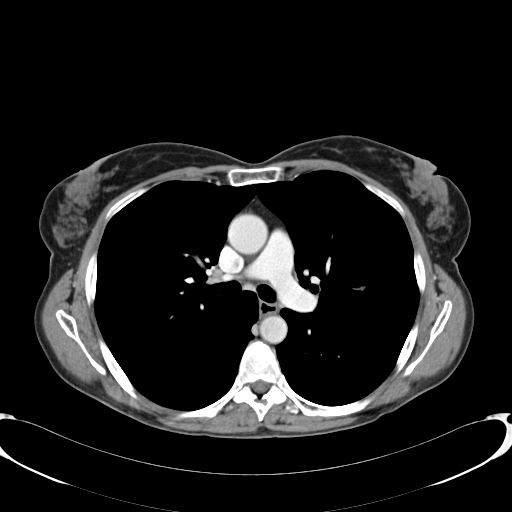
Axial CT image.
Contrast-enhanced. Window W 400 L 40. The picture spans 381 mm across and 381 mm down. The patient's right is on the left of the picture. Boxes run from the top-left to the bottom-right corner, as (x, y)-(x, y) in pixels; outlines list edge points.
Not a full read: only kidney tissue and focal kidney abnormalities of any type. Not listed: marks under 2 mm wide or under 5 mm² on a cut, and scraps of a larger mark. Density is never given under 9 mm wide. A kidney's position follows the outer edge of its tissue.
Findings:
The slice lies above the level of the kidneys, by about 16 cm; no kidney tissue is cut.